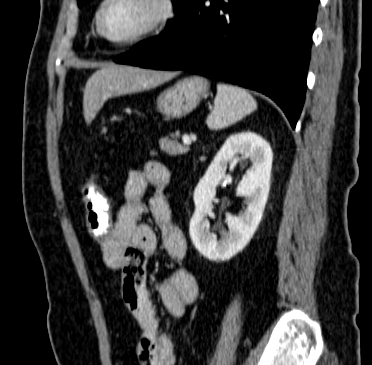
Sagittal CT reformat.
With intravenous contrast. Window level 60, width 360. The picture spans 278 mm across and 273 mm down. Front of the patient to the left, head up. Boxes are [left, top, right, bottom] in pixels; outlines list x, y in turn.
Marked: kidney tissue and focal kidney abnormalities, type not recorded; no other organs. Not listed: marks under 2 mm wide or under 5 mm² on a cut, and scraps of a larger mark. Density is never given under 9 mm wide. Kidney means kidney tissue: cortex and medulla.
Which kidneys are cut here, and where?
The left renal parenchyma is at [187, 128, 274, 265].
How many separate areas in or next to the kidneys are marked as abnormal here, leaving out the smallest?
None to list on this cut.